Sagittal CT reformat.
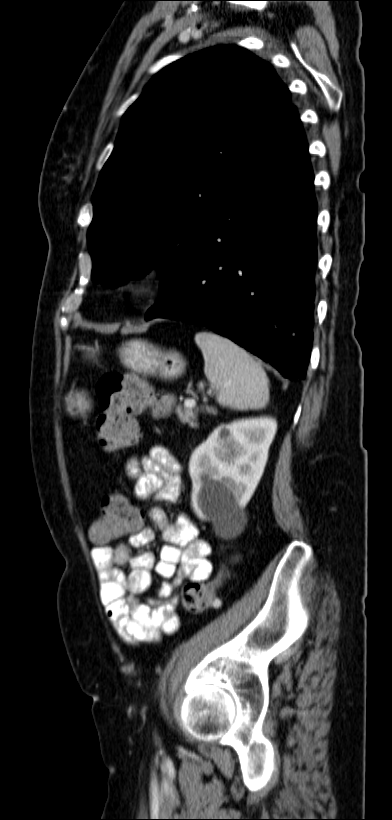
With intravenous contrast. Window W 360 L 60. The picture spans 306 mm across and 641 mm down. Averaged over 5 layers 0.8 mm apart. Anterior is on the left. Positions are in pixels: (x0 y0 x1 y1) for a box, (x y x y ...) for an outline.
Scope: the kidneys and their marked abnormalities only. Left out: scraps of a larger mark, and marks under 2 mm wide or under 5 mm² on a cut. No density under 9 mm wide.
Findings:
Left kidney tissue: outline (249 418 273 418 275 419 277 424 276 433 272 444 269 447 268 459 264 468 264 472 245 510 239 505 236 495 233 493 233 490 227 485 227 482 211 479 208 474 204 474 202 476 204 483 197 495 198 505 203 514 213 521 213 526 208 522 199 517 192 507 192 481 189 472 191 455 194 450 218 426 234 422 236 420).
| Finding | Site and notes | Size | Density | Location |
|---|---|---|---|---|
| focal lesion, left kidney | lower pole | 56 x 33 mm | mean about 10 HU, close to water in density, lower than the kidney tissue beside it (about 110 HU) | outline (203 474 209 474 213 479 228 482 228 485 231 488 233 488 233 492 236 494 239 504 247 511 244 529 241 534 234 538 232 541 224 540 216 534 213 522 205 517 198 507 197 494 203 483) |
| focal lesion, left kidney | anterior part | 10 x 8 mm | - | (218 427 231 441) |